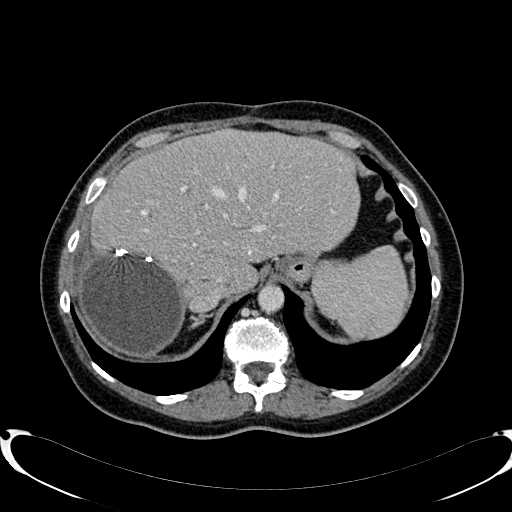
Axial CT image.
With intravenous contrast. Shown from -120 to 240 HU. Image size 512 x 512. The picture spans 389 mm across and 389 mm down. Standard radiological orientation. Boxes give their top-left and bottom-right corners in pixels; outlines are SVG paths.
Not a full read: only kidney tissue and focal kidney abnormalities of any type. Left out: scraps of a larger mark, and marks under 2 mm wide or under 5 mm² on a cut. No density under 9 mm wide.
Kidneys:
This slice is less than 3 cm above the level of the kidneys and shows no kidney.